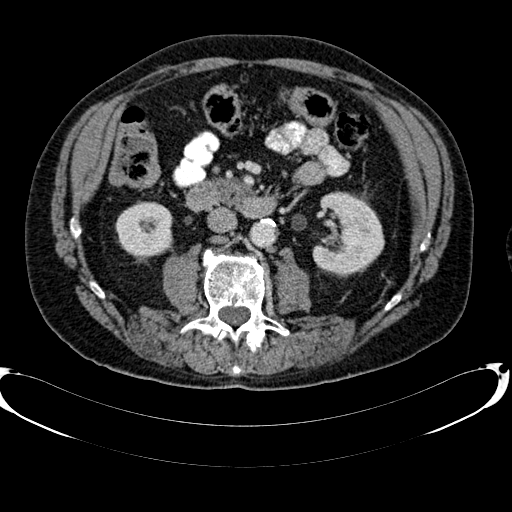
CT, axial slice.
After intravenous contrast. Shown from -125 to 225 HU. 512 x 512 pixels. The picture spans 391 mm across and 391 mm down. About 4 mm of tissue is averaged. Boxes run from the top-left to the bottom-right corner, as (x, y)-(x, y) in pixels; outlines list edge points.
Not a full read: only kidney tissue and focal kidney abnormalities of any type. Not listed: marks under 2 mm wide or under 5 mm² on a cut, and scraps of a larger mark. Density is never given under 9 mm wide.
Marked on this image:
Right kidney tissue: (115, 200)-(175, 260); the slice crosses its lower pole. Left kidney tissue: (311, 190)-(386, 276), cut through its interpolar region.
No focal abnormality is marked in either kidney on this image.